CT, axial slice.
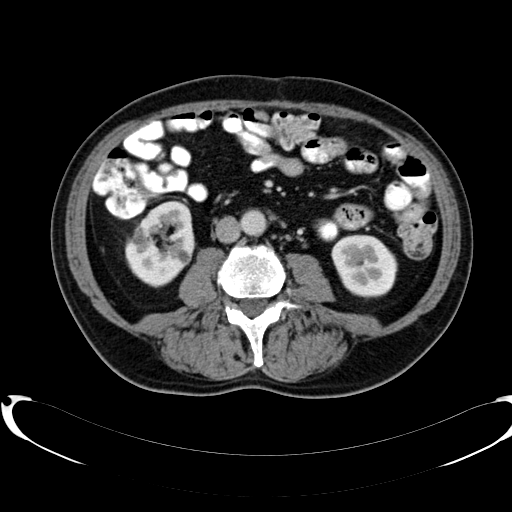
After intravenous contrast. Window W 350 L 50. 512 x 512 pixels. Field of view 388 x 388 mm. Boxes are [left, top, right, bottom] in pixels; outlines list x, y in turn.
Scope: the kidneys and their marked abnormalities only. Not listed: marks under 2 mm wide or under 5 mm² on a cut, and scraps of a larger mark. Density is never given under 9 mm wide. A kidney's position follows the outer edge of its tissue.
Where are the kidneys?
Right kidney tissue: outline [169, 201, 182, 203, 190, 210, 191, 223, 193, 224, 194, 251, 191, 254, 191, 256, 185, 251, 181, 251, 179, 253, 179, 258, 183, 262, 187, 263, 186, 267, 184, 267, 182, 271, 172, 281, 162, 286, 152, 286, 146, 284, 133, 273, 131, 268, 129, 267, 127, 256, 125, 255, 125, 247, 127, 246, 128, 240, 132, 238, 133, 242, 137, 246, 141, 248, 146, 246, 147, 239, 142, 229, 140, 227, 137, 229, 136, 227, 143, 221, 153, 208]. The left renal parenchyma is at [329, 233, 399, 299], at the level of its lower pole.
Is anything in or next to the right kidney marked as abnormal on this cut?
Yes. 16 x 11 mm lesion of the right kidney, lateral part, at [132, 226, 148, 249]; about 40 HU inside, lower than the kidney tissue beside it (about 145 HU). The right kidney has a lesion of 10 x 7 mm, posteromedial part, at [178, 250, 191, 263].
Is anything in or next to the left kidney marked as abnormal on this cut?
No. No lesion is recorded in the left kidney on this cut.